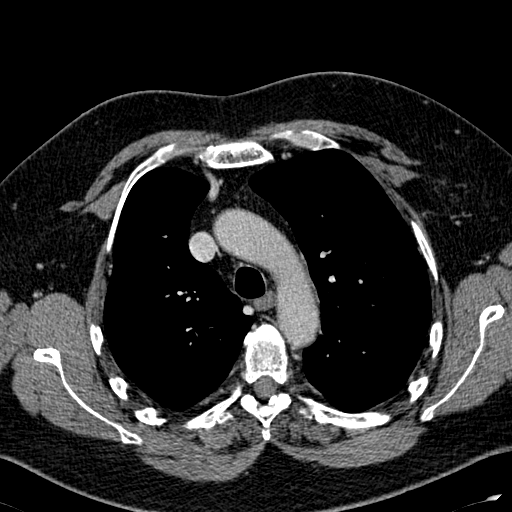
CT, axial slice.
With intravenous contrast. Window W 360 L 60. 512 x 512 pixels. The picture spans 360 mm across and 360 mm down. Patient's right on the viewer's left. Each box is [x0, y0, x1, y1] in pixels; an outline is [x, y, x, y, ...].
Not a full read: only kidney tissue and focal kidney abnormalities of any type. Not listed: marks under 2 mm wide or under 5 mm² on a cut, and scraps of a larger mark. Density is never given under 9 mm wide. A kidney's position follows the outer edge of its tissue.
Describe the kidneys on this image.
This slice is roughly 19 cm above the level of the kidneys and shows no kidney.